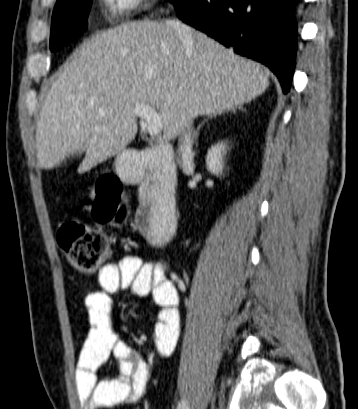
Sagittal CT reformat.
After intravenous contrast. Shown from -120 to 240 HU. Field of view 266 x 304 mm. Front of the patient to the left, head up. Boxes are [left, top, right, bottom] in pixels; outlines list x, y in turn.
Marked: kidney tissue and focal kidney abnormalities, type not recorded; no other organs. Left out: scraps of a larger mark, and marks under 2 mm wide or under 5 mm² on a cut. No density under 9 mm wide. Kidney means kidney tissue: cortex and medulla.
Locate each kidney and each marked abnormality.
Right kidney [205, 140, 227, 177].
The right kidney shows no marked lesion here.